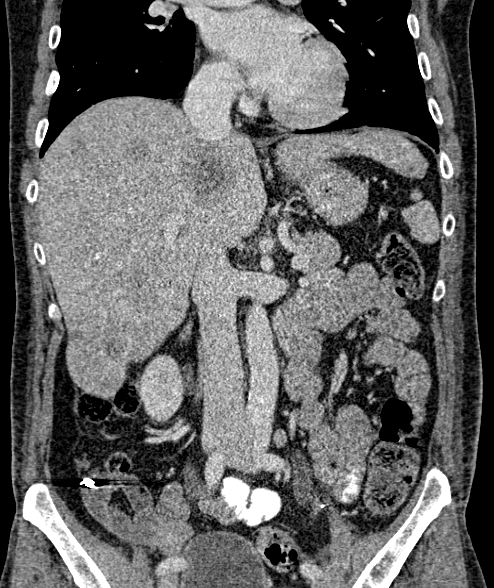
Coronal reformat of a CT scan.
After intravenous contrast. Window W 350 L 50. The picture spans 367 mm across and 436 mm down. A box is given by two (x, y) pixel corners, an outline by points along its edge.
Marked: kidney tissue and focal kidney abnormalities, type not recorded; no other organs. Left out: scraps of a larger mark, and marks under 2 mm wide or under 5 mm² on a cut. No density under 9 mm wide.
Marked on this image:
Right kidney tissue: (138, 355)-(183, 422). The left kidney is not seen on this cut.
No lesion is recorded in the right kidney on this cut.